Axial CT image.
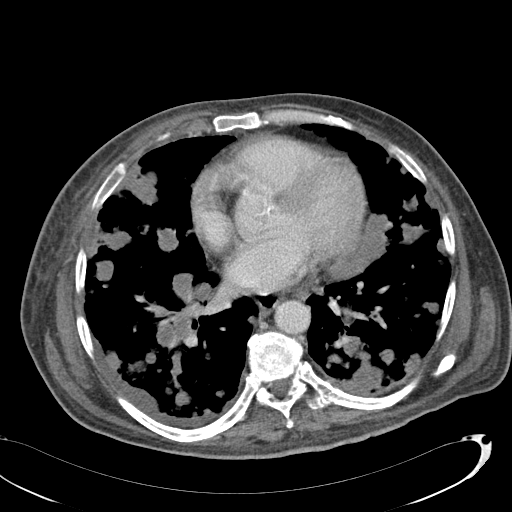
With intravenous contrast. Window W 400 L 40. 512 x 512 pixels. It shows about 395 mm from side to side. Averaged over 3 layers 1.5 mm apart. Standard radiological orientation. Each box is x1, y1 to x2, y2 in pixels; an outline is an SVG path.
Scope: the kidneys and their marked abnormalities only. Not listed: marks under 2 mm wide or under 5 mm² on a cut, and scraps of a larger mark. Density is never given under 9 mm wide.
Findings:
The slice lies above the level of the kidneys, by about 9 cm; no kidney tissue is cut.